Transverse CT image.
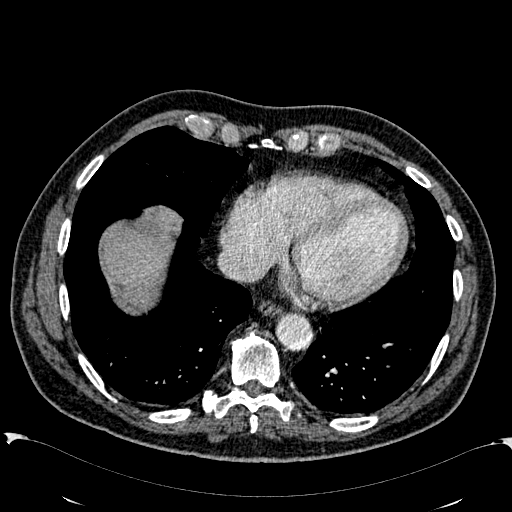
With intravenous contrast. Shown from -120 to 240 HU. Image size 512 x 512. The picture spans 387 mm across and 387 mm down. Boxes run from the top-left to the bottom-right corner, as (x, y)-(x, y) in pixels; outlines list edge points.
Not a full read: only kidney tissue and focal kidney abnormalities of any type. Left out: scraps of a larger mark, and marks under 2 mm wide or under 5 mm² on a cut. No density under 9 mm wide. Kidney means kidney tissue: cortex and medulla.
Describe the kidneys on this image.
The slice lies above the level of the kidneys, by about 6 cm; no kidney tissue is cut.